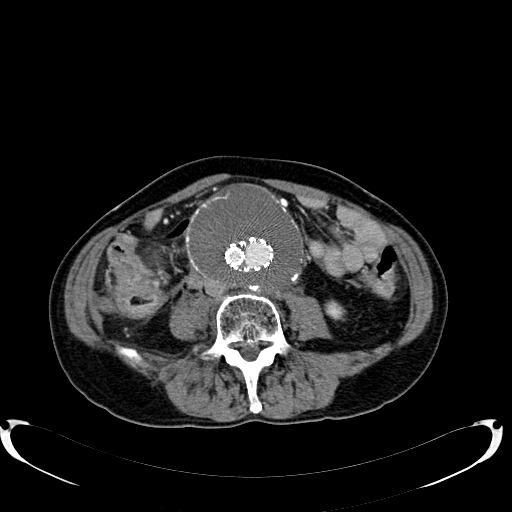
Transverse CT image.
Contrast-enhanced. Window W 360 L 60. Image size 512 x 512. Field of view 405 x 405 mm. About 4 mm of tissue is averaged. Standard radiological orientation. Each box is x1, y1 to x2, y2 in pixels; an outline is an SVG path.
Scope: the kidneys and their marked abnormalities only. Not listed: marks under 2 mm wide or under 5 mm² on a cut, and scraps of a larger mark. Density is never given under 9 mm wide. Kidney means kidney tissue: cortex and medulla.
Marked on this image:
The right kidney is not seen on this cut. The left renal parenchyma is at x1=324 y1=299 x2=347 y2=321, cut through its lower pole.
No focal abnormality is marked in the left kidney on this image.